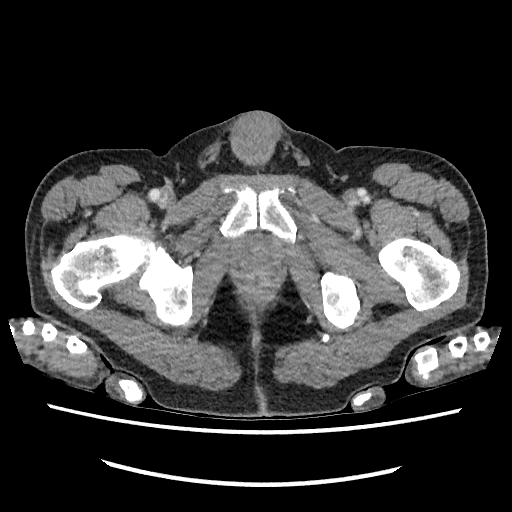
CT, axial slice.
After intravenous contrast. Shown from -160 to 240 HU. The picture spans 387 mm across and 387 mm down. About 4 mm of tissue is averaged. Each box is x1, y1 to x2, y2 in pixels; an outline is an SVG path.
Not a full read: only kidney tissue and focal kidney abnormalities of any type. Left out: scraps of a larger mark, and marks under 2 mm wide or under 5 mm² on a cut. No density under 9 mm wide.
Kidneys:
The slice lies below the level of the kidney, by roughly 21 cm; no kidney tissue is cut.